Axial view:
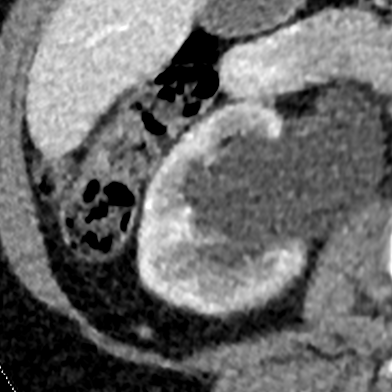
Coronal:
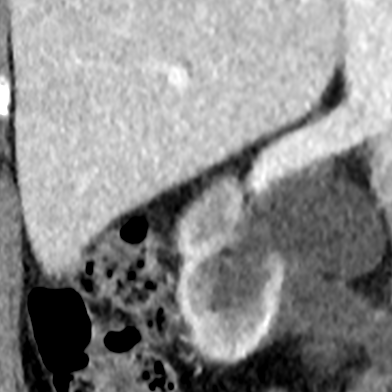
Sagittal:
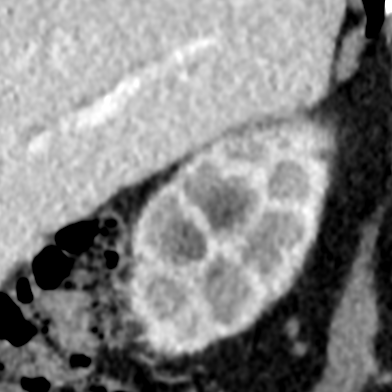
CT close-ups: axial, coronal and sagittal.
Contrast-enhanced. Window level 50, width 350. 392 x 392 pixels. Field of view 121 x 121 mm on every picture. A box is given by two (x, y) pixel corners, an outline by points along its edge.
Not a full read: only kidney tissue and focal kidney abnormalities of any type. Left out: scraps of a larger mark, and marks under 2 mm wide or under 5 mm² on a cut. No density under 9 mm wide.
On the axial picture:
The right renal parenchyma is at (134, 102)-(309, 318).
The right kidney shows no marked lesion here.
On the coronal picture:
The right renal parenchyma is at (176, 176)-(290, 367).
No focal abnormality is marked in the right kidney on this image.
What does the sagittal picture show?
Right kidney (129, 122)-(334, 357).
No lesion is recorded in the right kidney on this cut.